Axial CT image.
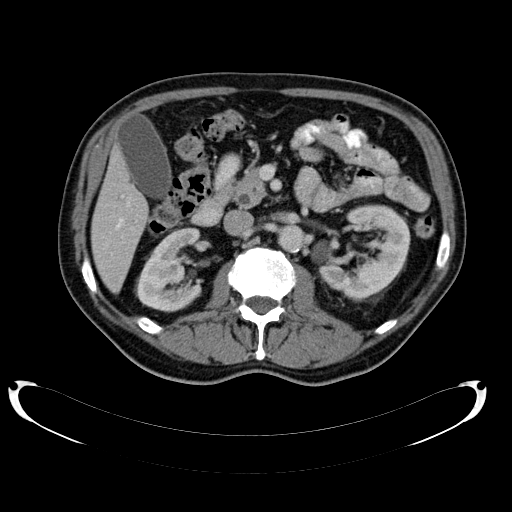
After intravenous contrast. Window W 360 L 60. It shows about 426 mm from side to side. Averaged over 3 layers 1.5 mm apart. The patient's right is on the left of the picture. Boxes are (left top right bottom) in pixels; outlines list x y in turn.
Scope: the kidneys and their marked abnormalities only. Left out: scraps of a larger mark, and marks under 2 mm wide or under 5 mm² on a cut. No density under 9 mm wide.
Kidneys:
Right kidney (135 226 203 313); the slice crosses its mid portion. Left kidney tissue: outline (371 206 384 206 396 212 403 219 407 229 409 230 410 243 404 262 396 277 387 286 371 296 364 298 354 298 344 294 340 290 332 286 324 278 321 266 325 265 329 261 344 271 352 275 355 275 359 271 360 264 362 265 367 260 374 259 379 254 382 250 385 238 384 229 376 222 355 225 352 224 348 217 353 211 359 208).
22 x 17 mm lesion of the left kidney, medial part, at (309 239 333 266); average density 15 HU, near water density.
The right kidney shows no marked lesion here.